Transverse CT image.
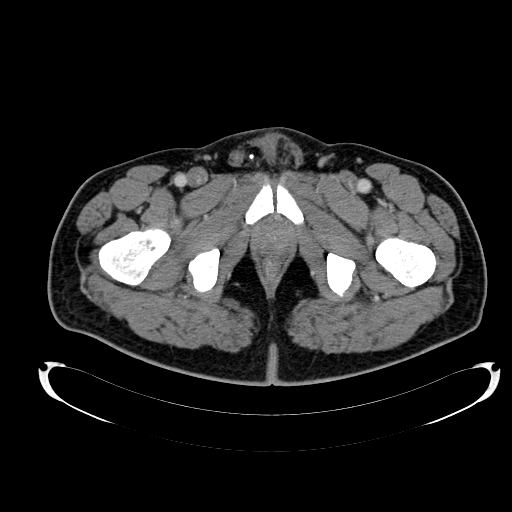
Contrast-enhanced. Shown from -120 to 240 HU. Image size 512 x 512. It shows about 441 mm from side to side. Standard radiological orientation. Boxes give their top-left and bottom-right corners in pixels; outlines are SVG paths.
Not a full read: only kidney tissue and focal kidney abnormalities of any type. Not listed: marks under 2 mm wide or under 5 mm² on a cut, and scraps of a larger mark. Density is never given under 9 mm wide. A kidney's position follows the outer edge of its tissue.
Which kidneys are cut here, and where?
The slice lies below the level of the kidneys, by roughly 20 cm; no kidney tissue is cut.
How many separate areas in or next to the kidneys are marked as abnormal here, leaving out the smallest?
None.